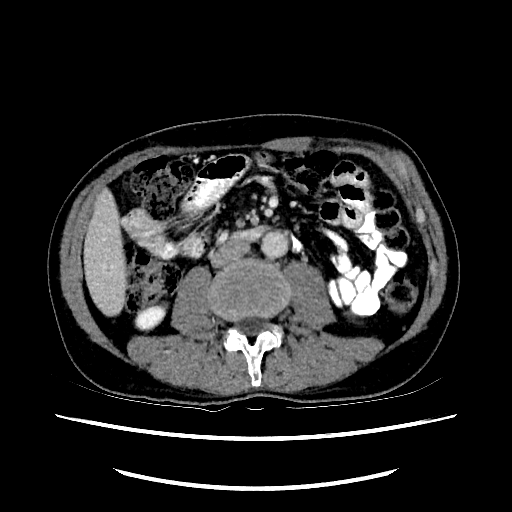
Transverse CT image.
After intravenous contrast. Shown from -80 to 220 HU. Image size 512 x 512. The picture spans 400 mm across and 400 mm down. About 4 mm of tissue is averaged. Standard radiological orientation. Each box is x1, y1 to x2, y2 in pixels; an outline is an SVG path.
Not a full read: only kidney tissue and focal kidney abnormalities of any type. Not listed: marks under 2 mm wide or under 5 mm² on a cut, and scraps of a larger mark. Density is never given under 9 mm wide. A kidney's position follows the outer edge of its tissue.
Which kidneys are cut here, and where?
The right renal parenchyma is at x1=135 y1=305 x2=168 y2=330, at the level of its lower third. This cut lies at the very end of the left kidney.
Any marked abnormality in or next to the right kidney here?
No. The right kidney shows no marked lesion here.
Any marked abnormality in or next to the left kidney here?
No.